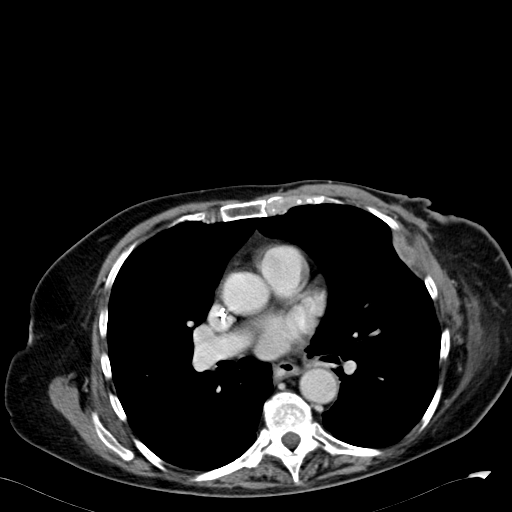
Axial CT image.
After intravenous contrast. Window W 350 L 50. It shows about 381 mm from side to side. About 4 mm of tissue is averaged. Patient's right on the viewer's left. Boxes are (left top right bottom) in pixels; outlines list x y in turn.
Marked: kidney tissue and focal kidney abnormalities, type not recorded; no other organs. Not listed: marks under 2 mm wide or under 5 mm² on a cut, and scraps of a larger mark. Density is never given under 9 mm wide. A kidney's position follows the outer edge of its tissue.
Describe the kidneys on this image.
No kidney is on this slice, which lies roughly 10 cm above the level of the kidneys.